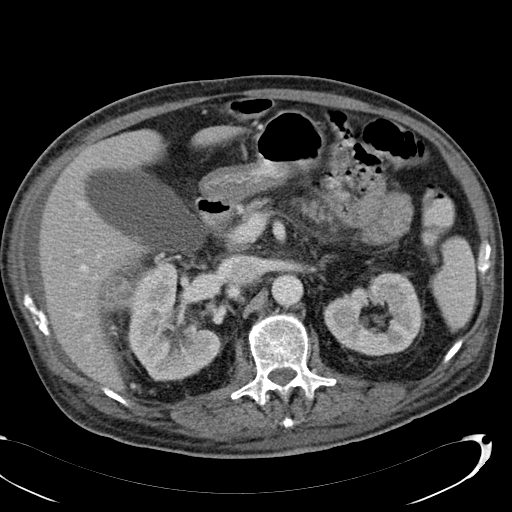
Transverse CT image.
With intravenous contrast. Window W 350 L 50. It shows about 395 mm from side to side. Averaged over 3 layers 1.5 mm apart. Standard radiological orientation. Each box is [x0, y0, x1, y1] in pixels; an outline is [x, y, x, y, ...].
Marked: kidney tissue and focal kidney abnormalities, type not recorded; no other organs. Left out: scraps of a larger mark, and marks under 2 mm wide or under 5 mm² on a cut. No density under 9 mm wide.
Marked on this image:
Right kidney tissue: outline [161, 263, 171, 263, 176, 268, 176, 272, 178, 273, 178, 280, 176, 281, 175, 302, 172, 306, 171, 319, 169, 324, 167, 325, 165, 332, 163, 333, 170, 343, 170, 353, 179, 353, 181, 349, 190, 349, 198, 336, 198, 332, 200, 331, 213, 332, 219, 338, 220, 342, 219, 353, 214, 357, 214, 359, 211, 360, 209, 364, 199, 369, 191, 376, 182, 378, 181, 380, 154, 380, 149, 375, 148, 370, 144, 367, 144, 365, 140, 362, 134, 352, 131, 350, 130, 341, 128, 340, 128, 333, 130, 332, 131, 322, 131, 309, 129, 306, 133, 295, 133, 291, 136, 291, 137, 285, 139, 284, 145, 273]. The left renal parenchyma is at [322, 271, 423, 358].
| Finding and side | Description | Size on this cut | Attenuation | Position |
|---|---|---|---|---|
| lesion, right kidney | anterolateral part | 32 x 26 mm | mean about 55 HU, lower than the kidney tissue beside it (about 105 HU) | outline [111, 277, 123, 277, 130, 281, 133, 288, 133, 296, 129, 304, 129, 307, 119, 312, 115, 311, 110, 314, 104, 314, 100, 308, 100, 293, 104, 282] |
No focal abnormality is marked in the left kidney on this image.